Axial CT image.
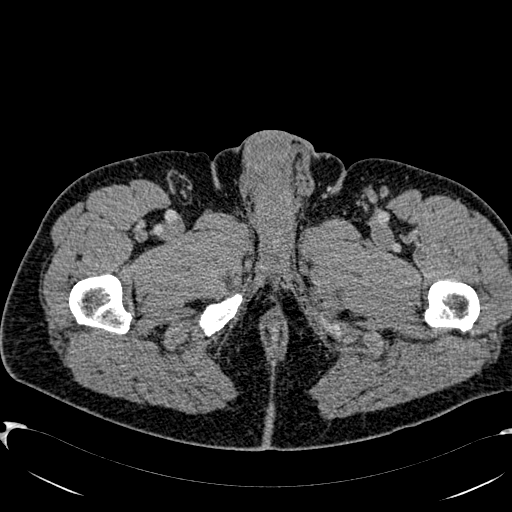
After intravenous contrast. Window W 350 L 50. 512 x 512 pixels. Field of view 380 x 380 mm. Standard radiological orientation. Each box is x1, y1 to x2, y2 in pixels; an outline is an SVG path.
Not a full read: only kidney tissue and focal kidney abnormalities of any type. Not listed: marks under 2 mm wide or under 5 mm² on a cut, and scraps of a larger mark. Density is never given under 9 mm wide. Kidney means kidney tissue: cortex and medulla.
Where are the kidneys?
The slice lies below the level of the kidney, by roughly 25 cm; no kidney tissue is cut.
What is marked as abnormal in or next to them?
None.